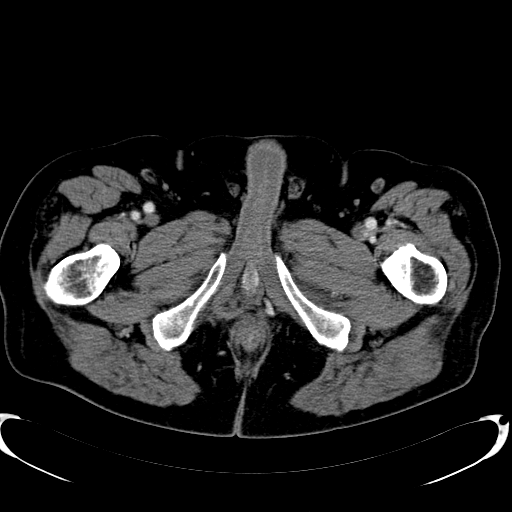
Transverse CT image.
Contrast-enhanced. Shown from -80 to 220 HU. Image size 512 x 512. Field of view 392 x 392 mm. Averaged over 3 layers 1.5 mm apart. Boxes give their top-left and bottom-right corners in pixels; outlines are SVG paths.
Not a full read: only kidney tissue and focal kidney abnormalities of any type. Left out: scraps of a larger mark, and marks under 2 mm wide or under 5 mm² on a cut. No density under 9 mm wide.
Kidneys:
This slice is about 20 cm below the level of the kidneys and shows no kidney.